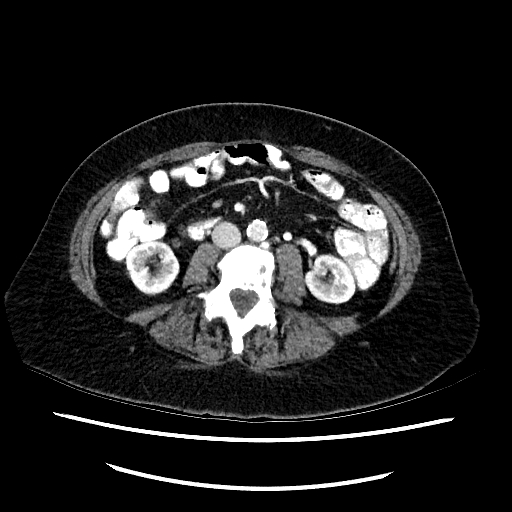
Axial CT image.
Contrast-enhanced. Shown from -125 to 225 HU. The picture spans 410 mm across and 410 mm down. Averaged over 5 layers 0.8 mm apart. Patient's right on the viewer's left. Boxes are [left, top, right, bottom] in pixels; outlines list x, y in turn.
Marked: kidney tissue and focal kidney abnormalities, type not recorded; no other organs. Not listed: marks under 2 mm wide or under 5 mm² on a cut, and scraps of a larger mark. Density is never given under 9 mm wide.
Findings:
Right kidney tissue: outline [148, 241, 162, 241, 162, 243, 167, 244, 175, 254, 179, 262, 179, 272, 169, 287, 155, 294, 147, 293, 139, 289, 131, 277, 130, 271, 127, 269, 126, 262, 128, 253, 133, 247, 142, 242]. Left kidney tissue: outline [323, 254, 329, 254, 342, 261, 355, 281, 356, 287, 354, 294, 349, 300, 343, 303, 328, 303, 321, 301, 311, 294, 307, 286, 306, 273, 308, 271, 316, 273, 325, 282, 329, 283, 332, 281, 334, 274, 329, 270, 318, 269, 315, 265, 315, 259, 319, 255], cut through its lower third.
| Finding | Site and notes | Size | Density | Location |
|---|---|---|---|---|
| focal lesion, right kidney | lateral part | 0.8 x 0.4 cm | - | [125, 268, 132, 280] |
The left kidney shows no marked focal lesion here.